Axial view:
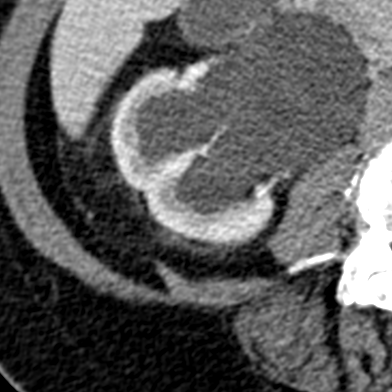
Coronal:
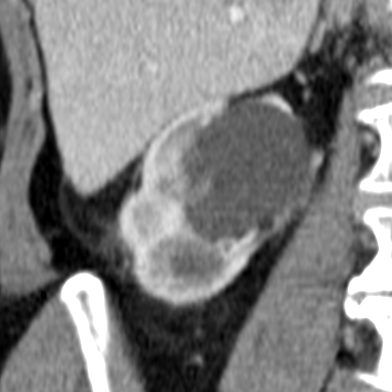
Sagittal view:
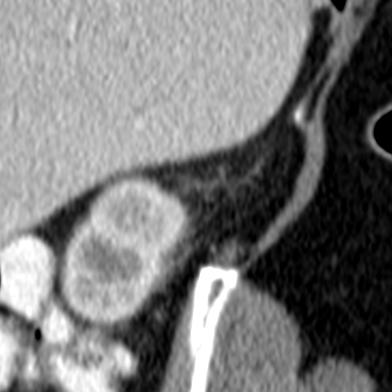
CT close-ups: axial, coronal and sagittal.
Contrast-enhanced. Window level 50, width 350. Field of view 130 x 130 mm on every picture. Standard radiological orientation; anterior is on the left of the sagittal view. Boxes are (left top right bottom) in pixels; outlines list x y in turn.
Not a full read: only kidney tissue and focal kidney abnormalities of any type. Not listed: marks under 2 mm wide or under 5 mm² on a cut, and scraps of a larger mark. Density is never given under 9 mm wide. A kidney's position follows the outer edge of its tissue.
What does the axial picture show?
Right kidney (108 66 278 249).
No abnormality is recorded in the right kidney on this cut.
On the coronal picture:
Right kidney tissue: (116 95 261 308).
No abnormality is recorded in the right kidney on this cut.
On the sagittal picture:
Right kidney (61 174 185 327).
No abnormality is recorded in the right kidney on this cut.